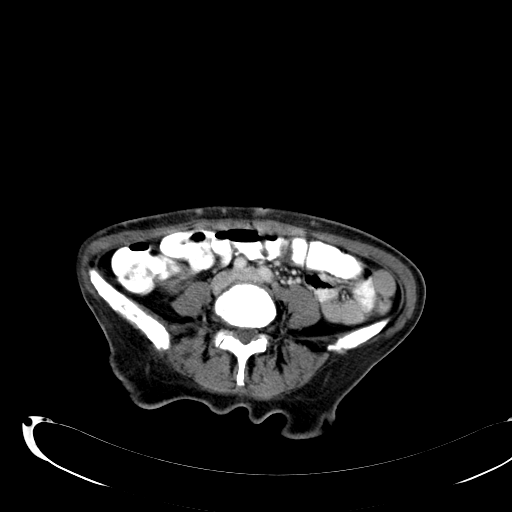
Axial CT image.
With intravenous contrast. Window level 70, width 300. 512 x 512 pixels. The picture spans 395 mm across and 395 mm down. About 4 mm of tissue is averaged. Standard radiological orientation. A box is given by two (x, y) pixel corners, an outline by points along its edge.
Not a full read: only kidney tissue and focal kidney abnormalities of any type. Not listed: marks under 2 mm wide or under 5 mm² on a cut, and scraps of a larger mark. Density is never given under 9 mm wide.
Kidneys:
The right renal parenchyma is at (165, 271)-(191, 293), at the level of its lower pole. The left kidney is not seen on this cut.